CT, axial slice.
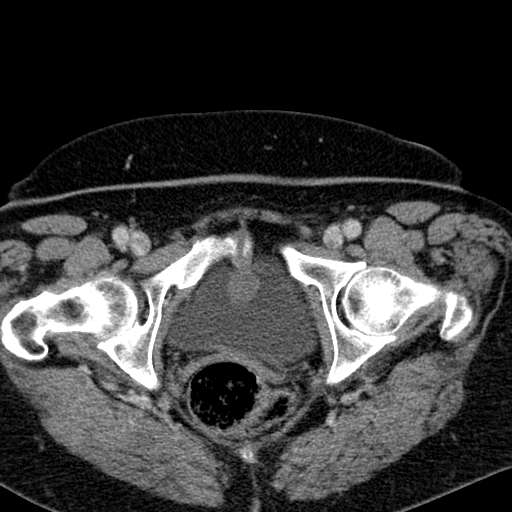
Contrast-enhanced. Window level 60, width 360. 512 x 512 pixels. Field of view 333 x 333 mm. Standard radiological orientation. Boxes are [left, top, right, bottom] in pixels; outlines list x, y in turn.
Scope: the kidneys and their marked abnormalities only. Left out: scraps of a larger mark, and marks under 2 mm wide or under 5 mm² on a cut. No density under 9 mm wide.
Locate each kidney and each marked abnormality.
The slice lies below the level of the kidneys, by roughly 17 cm; no kidney tissue is cut.